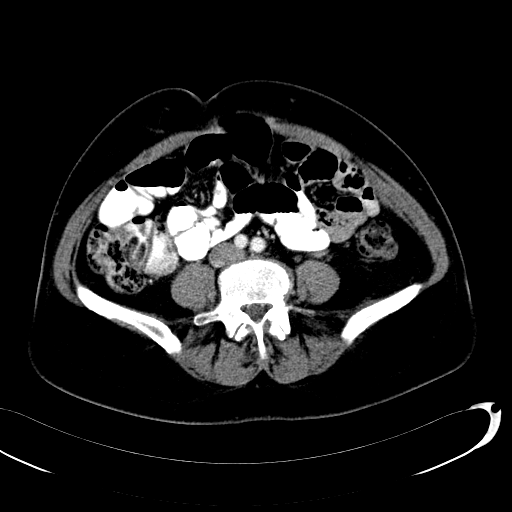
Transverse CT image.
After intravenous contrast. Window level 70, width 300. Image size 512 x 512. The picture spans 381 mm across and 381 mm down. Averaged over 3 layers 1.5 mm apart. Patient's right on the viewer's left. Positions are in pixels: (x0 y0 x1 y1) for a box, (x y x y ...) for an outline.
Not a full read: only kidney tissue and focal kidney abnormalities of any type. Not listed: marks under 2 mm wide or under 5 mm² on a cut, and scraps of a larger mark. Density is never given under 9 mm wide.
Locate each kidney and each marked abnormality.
No kidney is on this slice, which lies about 3 cm below the level of the kidneys.